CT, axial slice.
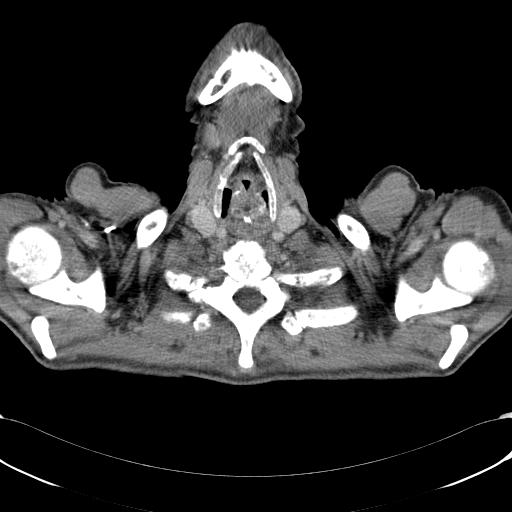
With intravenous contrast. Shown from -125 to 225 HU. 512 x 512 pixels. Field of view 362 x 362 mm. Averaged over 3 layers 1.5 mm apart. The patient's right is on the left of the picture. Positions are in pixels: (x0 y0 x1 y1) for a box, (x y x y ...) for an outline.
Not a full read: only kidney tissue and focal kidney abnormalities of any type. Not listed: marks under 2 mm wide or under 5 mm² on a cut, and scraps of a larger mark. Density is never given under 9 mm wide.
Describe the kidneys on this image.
No kidney is on this slice, which lies roughly 30 cm above the level of the kidneys.